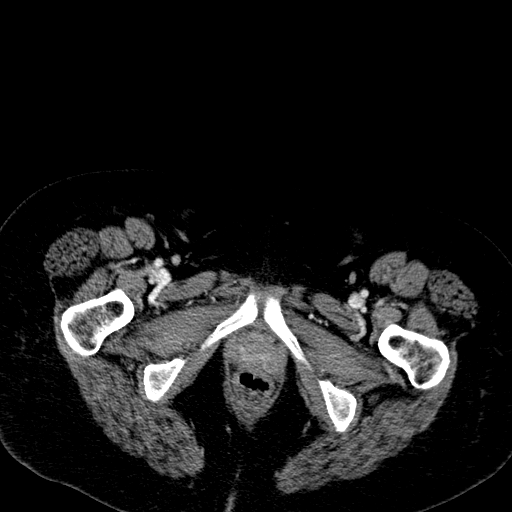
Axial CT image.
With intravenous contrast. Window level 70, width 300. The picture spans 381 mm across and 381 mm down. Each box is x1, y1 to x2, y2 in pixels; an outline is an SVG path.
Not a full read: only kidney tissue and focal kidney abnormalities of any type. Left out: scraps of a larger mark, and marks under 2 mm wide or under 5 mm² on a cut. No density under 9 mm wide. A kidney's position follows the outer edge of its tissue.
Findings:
This slice is roughly 19 cm below the level of the kidneys and shows no kidney.